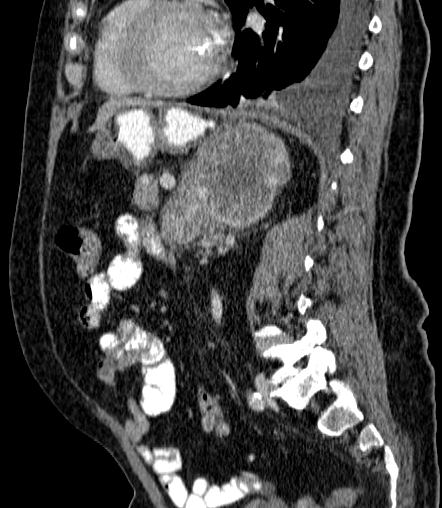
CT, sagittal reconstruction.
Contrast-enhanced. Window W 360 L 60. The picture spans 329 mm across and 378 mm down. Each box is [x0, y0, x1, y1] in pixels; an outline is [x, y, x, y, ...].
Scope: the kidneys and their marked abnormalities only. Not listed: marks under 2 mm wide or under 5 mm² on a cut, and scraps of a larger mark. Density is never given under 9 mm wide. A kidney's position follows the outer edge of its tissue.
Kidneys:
No left kidney tissue is outlined on this cut, only the mass.
- Mass next to the left kidney, 112 x 68 mm, outline [239, 121, 257, 123, 268, 131, 271, 135, 279, 139, 284, 147, 285, 157, 277, 174, 268, 209, 256, 218, 248, 222, 244, 222, 239, 226, 234, 226, 232, 228, 204, 228, 184, 244, 176, 244, 174, 242, 171, 242, 163, 235, 161, 228, 164, 208, 182, 188, 182, 183, 186, 180, 186, 175, 195, 158, 195, 155, 205, 143, 209, 139, 226, 131, 229, 131, 233, 127, 238, 125]; more likely arising from the adrenal gland than from the kidney; about 55 HU inside.